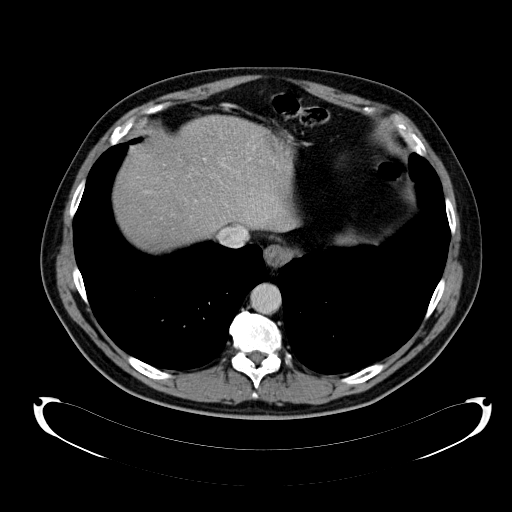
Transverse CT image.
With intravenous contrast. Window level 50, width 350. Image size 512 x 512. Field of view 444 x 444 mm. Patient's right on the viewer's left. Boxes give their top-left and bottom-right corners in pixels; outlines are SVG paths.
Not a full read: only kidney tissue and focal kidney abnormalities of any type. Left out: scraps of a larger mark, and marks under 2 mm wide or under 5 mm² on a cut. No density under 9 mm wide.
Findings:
This slice is about 7 cm above the level of the kidneys and shows no kidney.